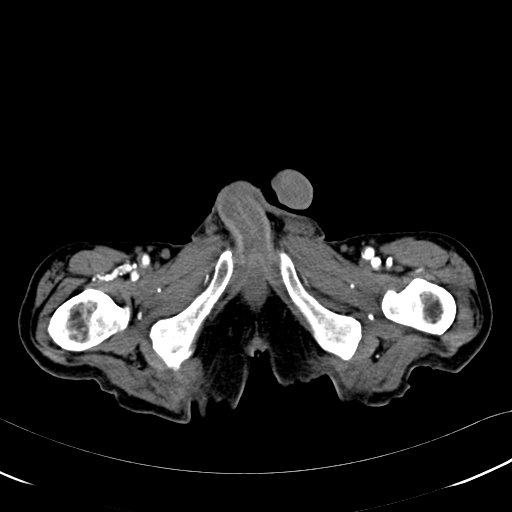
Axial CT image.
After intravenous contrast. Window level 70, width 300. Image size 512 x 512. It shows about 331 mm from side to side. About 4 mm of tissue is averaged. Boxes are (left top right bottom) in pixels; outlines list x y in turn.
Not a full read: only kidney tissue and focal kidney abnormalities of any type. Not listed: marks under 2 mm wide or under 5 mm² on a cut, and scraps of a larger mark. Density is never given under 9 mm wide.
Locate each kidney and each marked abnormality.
The slice lies below the level of the kidneys, by roughly 24 cm; no kidney tissue is cut.